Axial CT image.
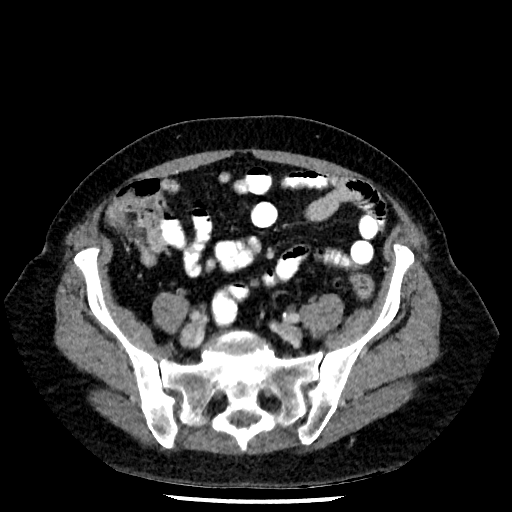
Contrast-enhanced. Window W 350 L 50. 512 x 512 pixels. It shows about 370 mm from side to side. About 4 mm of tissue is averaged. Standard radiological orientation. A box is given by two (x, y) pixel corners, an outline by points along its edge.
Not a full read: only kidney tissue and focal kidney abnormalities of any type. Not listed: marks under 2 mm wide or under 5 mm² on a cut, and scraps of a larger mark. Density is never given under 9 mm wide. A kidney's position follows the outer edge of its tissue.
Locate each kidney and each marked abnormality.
This slice is roughly 5 cm below the level of the kidneys and shows no kidney.